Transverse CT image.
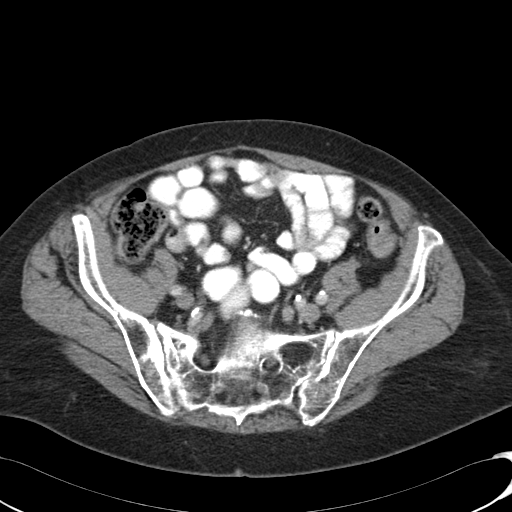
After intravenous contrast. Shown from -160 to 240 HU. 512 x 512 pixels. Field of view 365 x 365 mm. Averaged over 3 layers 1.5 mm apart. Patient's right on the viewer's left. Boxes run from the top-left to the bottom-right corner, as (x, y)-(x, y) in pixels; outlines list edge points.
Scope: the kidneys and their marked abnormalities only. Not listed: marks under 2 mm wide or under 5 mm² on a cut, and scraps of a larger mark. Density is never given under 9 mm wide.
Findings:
No kidney is on this slice, which lies roughly 6 cm below the level of the kidneys.